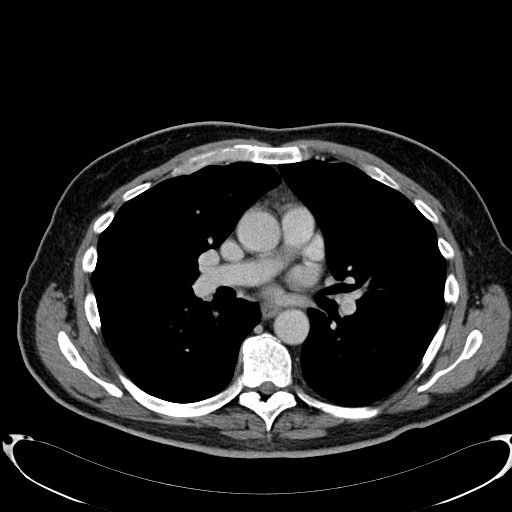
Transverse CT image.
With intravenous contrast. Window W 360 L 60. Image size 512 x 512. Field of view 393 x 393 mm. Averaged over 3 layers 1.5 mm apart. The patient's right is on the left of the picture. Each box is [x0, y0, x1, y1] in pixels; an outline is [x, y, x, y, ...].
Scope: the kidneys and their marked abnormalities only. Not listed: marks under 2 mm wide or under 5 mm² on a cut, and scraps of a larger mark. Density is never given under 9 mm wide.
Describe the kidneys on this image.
The slice lies above the level of the kidneys, by roughly 16 cm; no kidney tissue is cut.